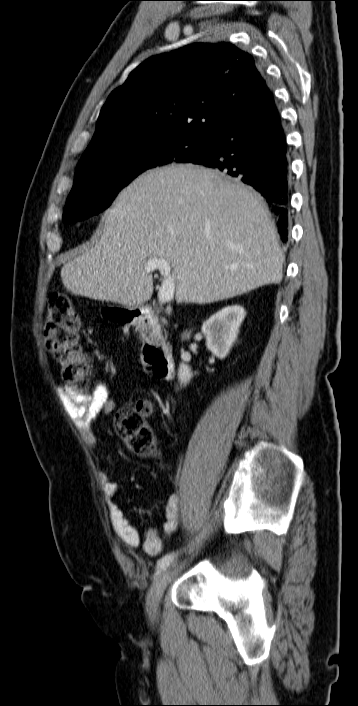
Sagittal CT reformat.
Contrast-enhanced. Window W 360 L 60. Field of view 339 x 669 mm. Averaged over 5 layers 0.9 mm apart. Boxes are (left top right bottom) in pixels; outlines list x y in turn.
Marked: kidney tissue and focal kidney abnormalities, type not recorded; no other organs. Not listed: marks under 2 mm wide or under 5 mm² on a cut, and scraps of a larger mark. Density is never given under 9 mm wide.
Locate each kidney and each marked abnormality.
Right kidney tissue: in two parts, outline (181 365 187 365 191 371 191 379 186 385 181 385 178 380 178 369 179 366) and outline (232 304 238 304 242 306 245 312 245 317 239 329 238 339 231 348 230 352 223 359 217 359 212 355 207 346 206 337 203 333 202 327 204 322 211 315 218 312 224 307).
The right kidney has a focal abnormality of 6 x 4 mm, lower pole, at (174 384 180 392).